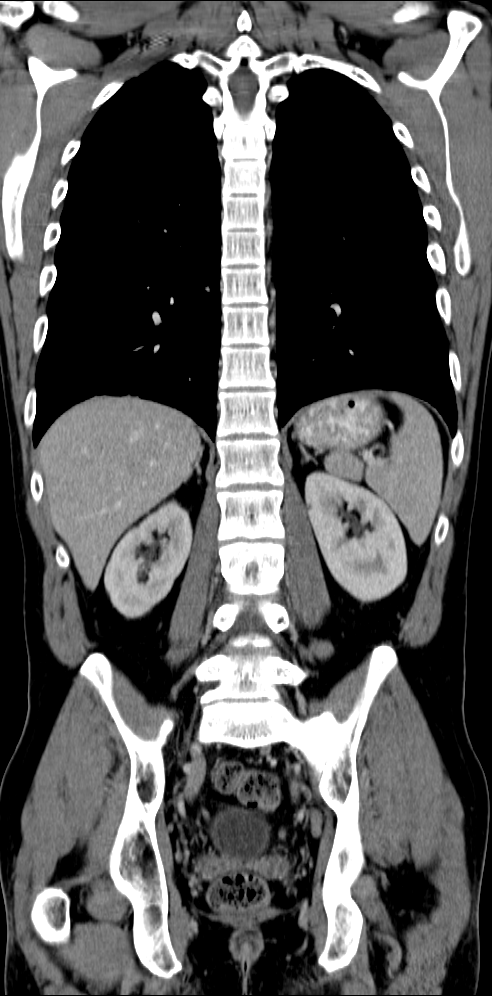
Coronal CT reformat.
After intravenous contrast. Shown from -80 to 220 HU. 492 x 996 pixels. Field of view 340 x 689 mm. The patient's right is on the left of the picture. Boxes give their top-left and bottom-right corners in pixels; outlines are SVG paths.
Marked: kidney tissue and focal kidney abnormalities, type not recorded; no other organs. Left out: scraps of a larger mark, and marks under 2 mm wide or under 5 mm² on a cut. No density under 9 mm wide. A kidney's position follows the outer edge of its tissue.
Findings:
Right kidney tissue: outline M168 503L178 504L183 510H186L189 517L192 528V542L189 555L182 570L173 582L166 597L159 601L145 614L141 616H128L120 612L111 601L108 591L104 584L105 571L112 559V554L114 550L120 543L122 538L128 532L138 527L148 516Z. Left kidney tissue: outline M314 473H325L328 475H332L345 482H351L357 486L365 488L381 499L396 516L402 532L406 550V576L404 580L390 593L376 600L365 601L359 599L344 588L330 573V570L321 552L318 541L312 528L311 522L308 518L309 505L306 503V484L309 476Z.
No focal abnormality is marked in the right kidney on this image.